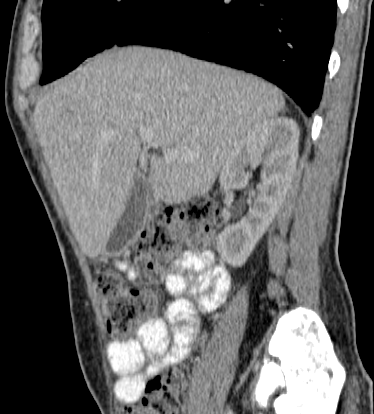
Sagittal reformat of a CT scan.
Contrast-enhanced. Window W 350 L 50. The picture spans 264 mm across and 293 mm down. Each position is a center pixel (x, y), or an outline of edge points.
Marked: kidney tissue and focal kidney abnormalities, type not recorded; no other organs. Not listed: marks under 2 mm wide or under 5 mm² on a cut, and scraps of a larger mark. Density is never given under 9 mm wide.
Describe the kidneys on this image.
Right kidney tissue: outline (275, 117) (291, 117) (298, 124) (300, 138) (298, 147) (298, 161) (296, 164) (295, 176) (289, 188) (287, 197) (277, 213) (266, 235) (259, 239) (260, 241) (257, 246) (243, 265) (239, 267) (230, 267) (220, 258) (216, 238) (221, 231) (226, 229) (232, 223) (236, 223) (250, 209) (259, 189) (263, 185) (261, 184) (262, 180) (259, 178) (259, 175) (263, 172) (263, 165) (261, 163) (255, 163) (249, 166) (246, 168) (251, 171) (248, 186) (232, 187) (231, 188) (234, 191) (231, 191) (230, 193) (222, 193) (220, 190) (221, 170) (227, 157) (229, 156) (236, 144) (262, 121) (266, 119) (273, 119).
The right kidney shows no marked abnormality here.